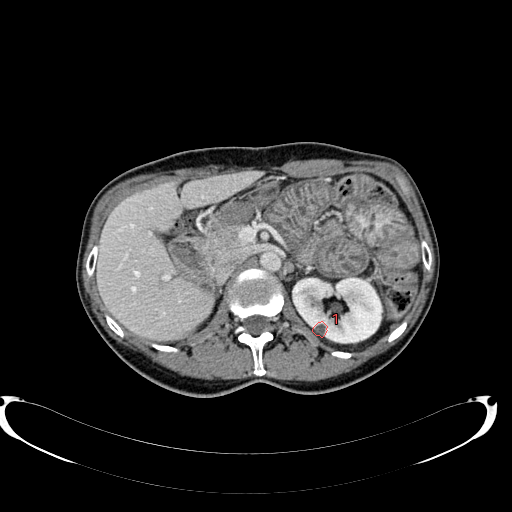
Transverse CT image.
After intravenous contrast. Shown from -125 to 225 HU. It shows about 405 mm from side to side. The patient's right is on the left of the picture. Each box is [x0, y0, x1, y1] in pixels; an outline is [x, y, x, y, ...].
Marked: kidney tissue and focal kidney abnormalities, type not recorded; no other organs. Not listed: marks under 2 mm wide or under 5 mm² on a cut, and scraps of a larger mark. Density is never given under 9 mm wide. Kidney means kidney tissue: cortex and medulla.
There is no right kidney. Left kidney tissue: outline [305, 278, 317, 278, 323, 280, 322, 281, 325, 283, 333, 285, 333, 296, 329, 298, 325, 297, 321, 301, 324, 306, 323, 311, 326, 314, 328, 311, 330, 312, 330, 319, 332, 318, 331, 316, 334, 316, 339, 320, 342, 315, 345, 315, 345, 312, 347, 313, 350, 310, 347, 302, 343, 300, 342, 296, 336, 290, 336, 286, 340, 281, 356, 279, 366, 282, 371, 286, 376, 292, 382, 306, 382, 318, 373, 334, 364, 340, 356, 343, 339, 343, 330, 340, 324, 335, 326, 327, 322, 323, 319, 324, 313, 329, 308, 322, 302, 317, 292, 299, 292, 291, 294, 286, 295, 287, 296, 284, 300, 282, 298, 281, 302, 281, 302, 279].
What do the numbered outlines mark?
1. The left kidney has a focal abnormality of 10 x 10 mm, posteromedial part, mean about 20 HU, hypodense to the adjacent parenchyma (160 HU).